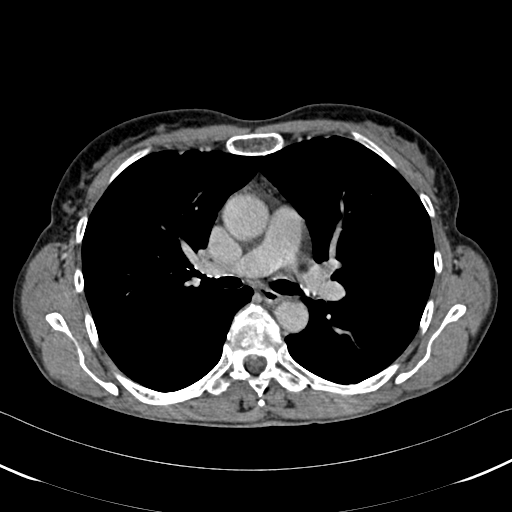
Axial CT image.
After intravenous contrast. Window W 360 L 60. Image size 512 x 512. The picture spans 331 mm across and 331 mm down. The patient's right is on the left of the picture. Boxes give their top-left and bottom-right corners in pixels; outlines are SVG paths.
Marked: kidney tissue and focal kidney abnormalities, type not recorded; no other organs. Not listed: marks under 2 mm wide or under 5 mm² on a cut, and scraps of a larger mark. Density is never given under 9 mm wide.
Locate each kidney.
The slice lies above the level of the kidneys, by roughly 15 cm; no kidney tissue is cut.
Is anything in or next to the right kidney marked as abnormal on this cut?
No.
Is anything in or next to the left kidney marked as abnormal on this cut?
No.